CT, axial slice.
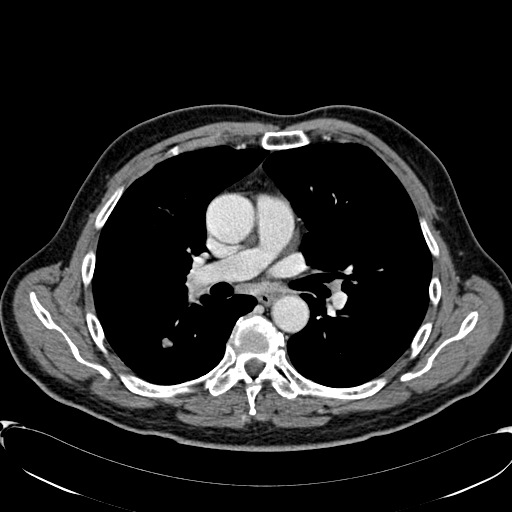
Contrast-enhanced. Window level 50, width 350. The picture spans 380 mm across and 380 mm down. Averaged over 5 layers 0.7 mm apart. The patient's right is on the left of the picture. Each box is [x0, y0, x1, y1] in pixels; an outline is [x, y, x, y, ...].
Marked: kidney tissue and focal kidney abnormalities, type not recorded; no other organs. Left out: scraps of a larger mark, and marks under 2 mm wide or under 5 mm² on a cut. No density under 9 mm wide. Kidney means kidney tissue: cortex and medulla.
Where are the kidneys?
No kidney is on this slice, which lies about 14 cm above the level of the kidney.
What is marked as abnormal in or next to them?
None.